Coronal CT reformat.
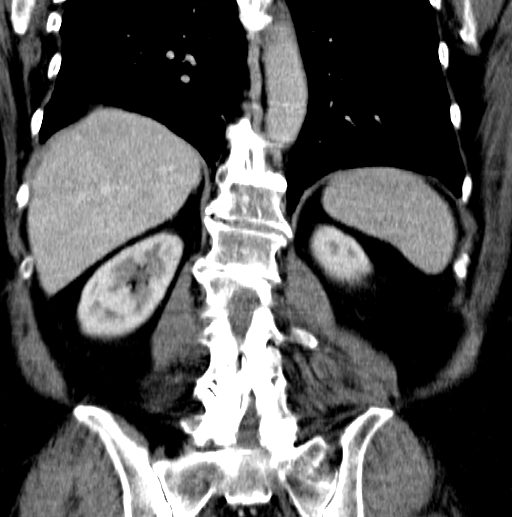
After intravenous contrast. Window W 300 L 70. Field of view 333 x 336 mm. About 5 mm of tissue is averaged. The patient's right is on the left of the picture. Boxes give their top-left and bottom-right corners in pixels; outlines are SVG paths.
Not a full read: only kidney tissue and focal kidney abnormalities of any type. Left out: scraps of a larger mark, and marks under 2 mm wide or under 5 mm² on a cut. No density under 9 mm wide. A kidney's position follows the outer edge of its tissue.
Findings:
Right kidney tissue: x1=77 y1=230 x2=184 y2=340. Left kidney x1=310 y1=224 x2=373 y2=284.
No lesion is recorded in the right kidney on this cut.